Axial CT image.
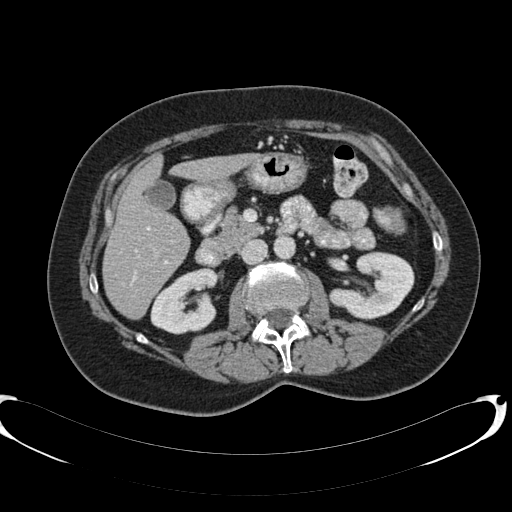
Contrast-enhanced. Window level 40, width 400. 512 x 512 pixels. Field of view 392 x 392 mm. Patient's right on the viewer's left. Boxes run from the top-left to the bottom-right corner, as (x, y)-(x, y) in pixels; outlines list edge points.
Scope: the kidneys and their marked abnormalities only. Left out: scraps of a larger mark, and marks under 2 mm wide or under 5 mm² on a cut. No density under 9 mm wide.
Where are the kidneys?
Right kidney (149, 267)-(219, 336), cut through its mid portion. Left kidney tissue: (328, 251)-(415, 321), at the level of its mid portion.
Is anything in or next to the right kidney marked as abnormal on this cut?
No. The right kidney shows no marked focal lesion here.
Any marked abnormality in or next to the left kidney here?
No. The left kidney shows no marked focal lesion here.